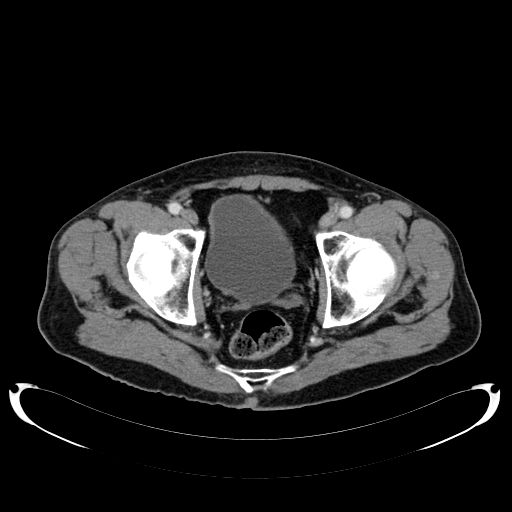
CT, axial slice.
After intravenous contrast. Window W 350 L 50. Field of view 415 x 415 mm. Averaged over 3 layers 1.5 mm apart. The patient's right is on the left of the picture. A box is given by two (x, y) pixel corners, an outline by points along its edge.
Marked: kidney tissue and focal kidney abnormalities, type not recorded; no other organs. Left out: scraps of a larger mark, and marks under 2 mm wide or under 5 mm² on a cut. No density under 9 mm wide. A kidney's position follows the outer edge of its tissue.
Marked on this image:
This slice is about 16 cm below the level of the kidneys and shows no kidney.